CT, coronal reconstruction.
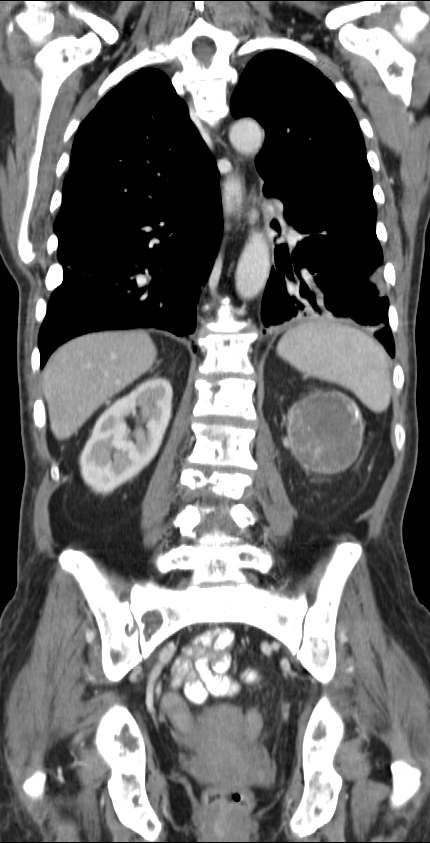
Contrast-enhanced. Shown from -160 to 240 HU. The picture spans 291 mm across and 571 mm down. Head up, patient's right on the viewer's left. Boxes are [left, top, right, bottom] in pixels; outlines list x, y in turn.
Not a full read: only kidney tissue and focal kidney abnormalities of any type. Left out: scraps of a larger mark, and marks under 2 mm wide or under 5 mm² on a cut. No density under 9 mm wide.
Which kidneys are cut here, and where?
Right kidney [78, 374, 174, 497]. No left kidney tissue is outlined on this cut, only the lesion.
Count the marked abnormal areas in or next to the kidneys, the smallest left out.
One.
58 x 53 mm lesion of the left kidney, outline [317, 390, 323, 392, 341, 392, 348, 396, 358, 405, 363, 420, 362, 421, 364, 423, 364, 442, 361, 445, 357, 457, 358, 459, 351, 465, 349, 465, 346, 470, 335, 474, 319, 474, 311, 469, 304, 469, 298, 463, 289, 449, 289, 443, 291, 441, 288, 433, 290, 423, 288, 420, 289, 410, 306, 396, 312, 394]; mean about 45 HU.
The right kidney shows no marked lesion here.